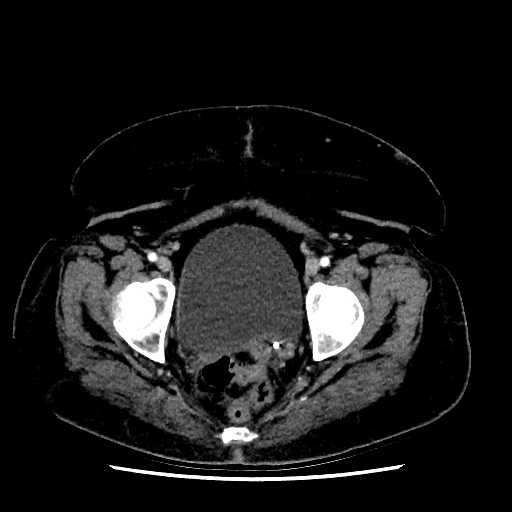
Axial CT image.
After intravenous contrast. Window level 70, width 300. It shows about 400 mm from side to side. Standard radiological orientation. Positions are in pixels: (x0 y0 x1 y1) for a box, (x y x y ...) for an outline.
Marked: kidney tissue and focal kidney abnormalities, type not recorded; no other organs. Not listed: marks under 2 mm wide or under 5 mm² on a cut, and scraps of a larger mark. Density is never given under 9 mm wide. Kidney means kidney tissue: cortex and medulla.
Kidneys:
This slice is roughly 12 cm below the level of the kidneys and shows no kidney.